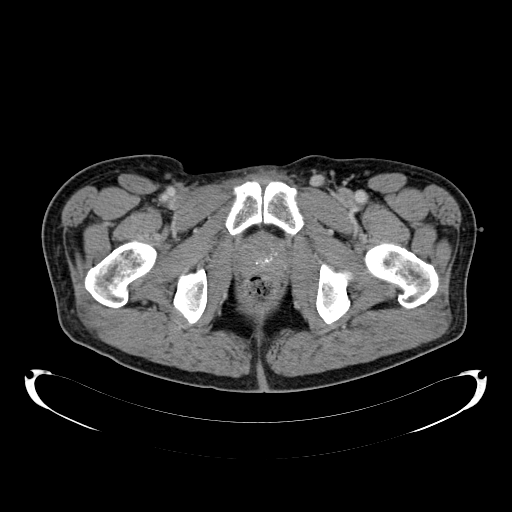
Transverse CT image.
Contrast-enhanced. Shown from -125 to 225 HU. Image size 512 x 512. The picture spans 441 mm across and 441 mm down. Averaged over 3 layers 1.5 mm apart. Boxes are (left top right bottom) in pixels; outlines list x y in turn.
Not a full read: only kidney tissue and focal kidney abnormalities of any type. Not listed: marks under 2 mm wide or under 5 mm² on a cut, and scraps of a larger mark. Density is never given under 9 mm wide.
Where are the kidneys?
No kidney is on this slice, which lies roughly 18 cm below the level of the kidneys.
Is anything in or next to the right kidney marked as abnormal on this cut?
No.
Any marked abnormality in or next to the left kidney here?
No.